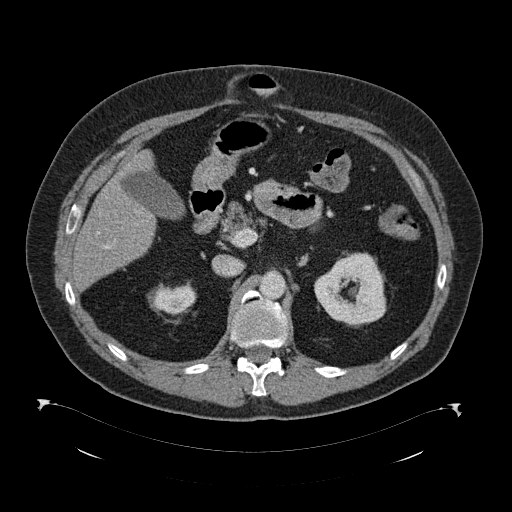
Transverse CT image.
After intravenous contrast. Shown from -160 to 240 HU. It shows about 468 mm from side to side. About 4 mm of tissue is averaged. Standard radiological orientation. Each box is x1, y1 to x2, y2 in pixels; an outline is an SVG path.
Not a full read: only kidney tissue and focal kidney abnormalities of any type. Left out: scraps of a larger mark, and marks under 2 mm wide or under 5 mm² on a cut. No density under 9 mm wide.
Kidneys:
The right renal parenchyma is at x1=152 y1=284 x2=198 y2=316, cut through its upper pole. The left renal parenchyma is at x1=313 y1=251 x2=388 y2=327.
No focal abnormality is marked in either kidney on this image.